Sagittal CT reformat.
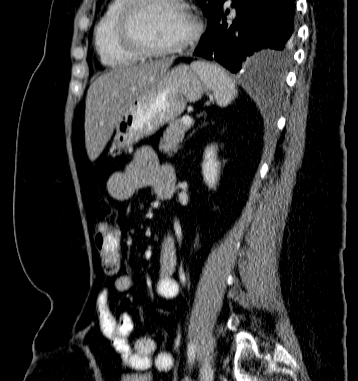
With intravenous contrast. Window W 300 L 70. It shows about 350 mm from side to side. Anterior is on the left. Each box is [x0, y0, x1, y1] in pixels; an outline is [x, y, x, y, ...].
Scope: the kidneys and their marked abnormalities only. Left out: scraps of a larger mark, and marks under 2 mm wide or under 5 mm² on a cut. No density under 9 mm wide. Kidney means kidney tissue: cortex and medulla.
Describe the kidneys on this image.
Left kidney tissue: [201, 144, 221, 189].
The left kidney shows no marked lesion here.